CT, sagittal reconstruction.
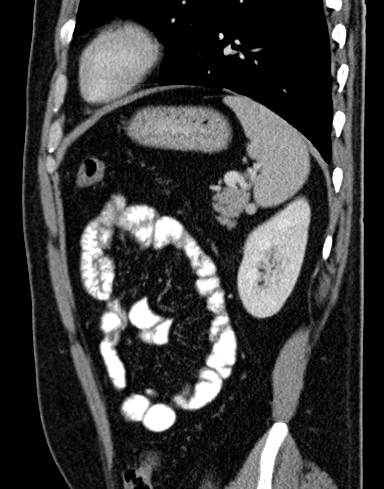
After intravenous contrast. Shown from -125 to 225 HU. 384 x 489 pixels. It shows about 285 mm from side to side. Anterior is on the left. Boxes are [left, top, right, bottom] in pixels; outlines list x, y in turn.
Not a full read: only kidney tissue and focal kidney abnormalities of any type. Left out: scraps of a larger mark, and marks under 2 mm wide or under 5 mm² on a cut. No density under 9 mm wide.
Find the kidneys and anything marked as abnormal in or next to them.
Left kidney [235, 198, 312, 321].
No abnormality is recorded in the left kidney on this cut.